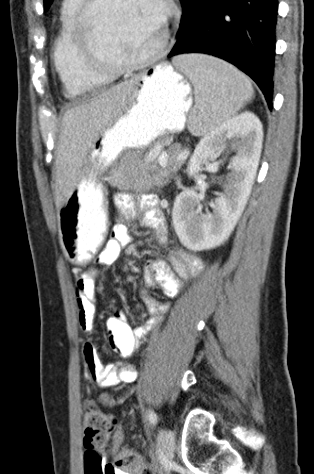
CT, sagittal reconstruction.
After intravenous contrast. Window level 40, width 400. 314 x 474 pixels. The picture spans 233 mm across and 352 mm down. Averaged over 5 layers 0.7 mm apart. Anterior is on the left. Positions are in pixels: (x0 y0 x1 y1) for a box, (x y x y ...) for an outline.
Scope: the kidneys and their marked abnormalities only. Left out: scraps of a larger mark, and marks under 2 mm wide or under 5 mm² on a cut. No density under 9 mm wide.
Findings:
Left kidney (170 110 265 254).
The left kidney shows no marked focal abnormality here.